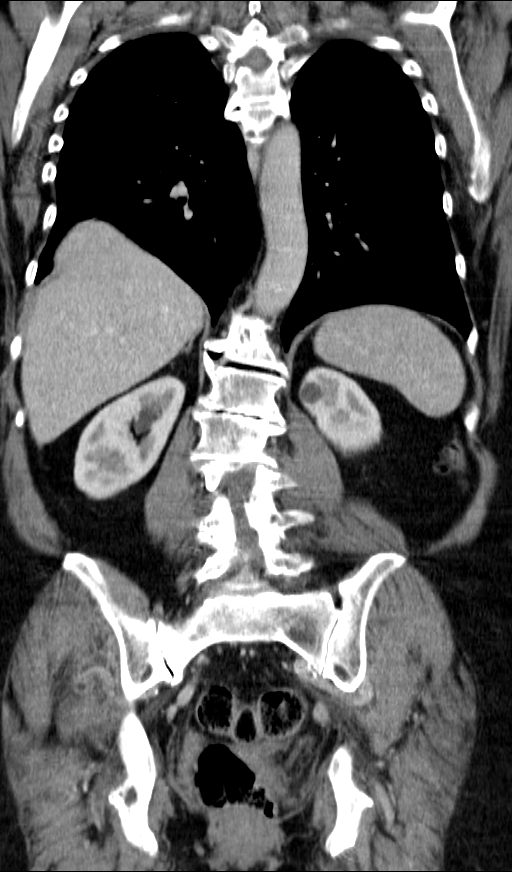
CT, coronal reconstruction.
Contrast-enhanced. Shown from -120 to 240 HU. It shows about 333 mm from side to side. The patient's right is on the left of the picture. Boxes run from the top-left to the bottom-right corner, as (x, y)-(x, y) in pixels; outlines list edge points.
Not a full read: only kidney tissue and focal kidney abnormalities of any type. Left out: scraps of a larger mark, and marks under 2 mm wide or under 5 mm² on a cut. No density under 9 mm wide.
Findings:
Right kidney (72, 373)-(187, 501). Left kidney tissue: outline (315, 367) (329, 367) (335, 371) (341, 372) (346, 376) (349, 376) (356, 381) (375, 405) (380, 417) (381, 436) (379, 441) (373, 446) (355, 452) (344, 452) (333, 445) (320, 430) (315, 419) (305, 405) (315, 403) (321, 396) (321, 389) (317, 383) (304, 382) (307, 374).
16 by 14 mm abnormality of the left kidney, medial upper pole, at (298, 381)-(323, 405); about 15 HU inside, near water density.
No abnormality is recorded in the right kidney on this cut.